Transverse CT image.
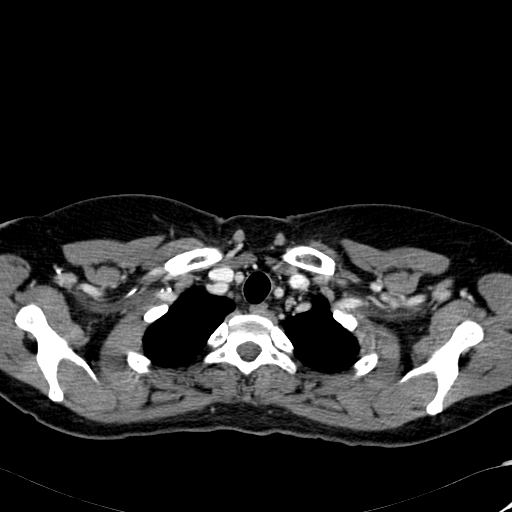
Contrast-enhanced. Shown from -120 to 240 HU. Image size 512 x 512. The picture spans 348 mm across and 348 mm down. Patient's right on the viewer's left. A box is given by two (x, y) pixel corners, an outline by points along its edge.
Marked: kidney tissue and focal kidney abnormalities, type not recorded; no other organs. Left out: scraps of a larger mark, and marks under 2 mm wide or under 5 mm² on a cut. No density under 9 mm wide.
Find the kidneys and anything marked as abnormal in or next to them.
No kidney is on this slice, which lies roughly 24 cm above the level of the kidneys.